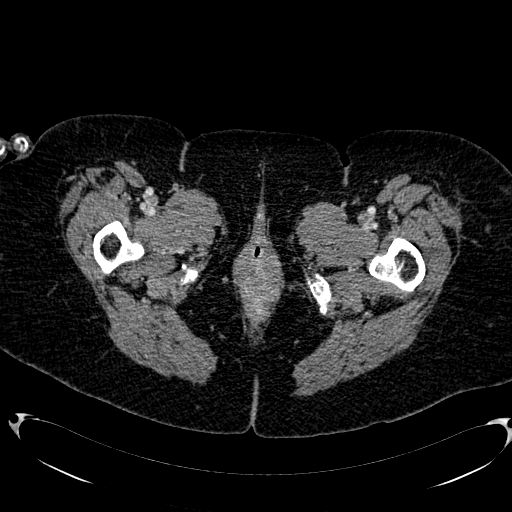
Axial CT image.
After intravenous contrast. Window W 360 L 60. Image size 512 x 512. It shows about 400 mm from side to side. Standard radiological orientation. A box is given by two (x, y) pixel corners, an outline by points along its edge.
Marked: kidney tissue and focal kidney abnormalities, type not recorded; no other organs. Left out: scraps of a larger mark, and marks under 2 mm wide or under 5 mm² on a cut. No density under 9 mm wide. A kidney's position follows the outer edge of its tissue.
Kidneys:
No kidney is on this slice, which lies roughly 19 cm below the level of the kidneys.